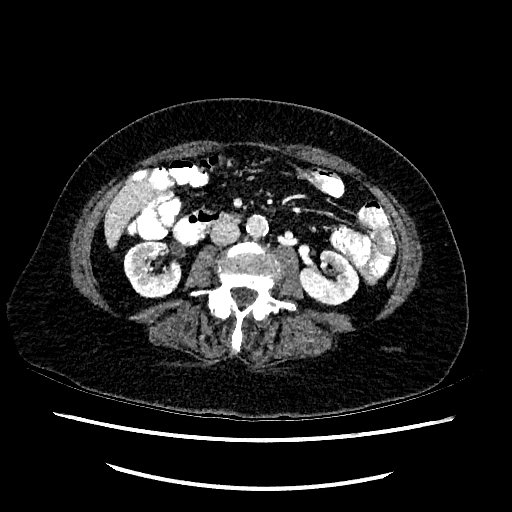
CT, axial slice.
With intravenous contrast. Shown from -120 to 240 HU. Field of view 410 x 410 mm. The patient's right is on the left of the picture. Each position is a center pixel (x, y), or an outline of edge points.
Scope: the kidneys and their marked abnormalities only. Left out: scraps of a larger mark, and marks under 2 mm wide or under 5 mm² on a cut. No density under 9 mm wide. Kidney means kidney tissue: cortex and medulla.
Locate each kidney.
Right kidney tissue: outline (144, 241) (155, 241) (163, 243) (168, 251) (165, 253) (163, 249) (161, 252) (161, 254) (152, 257) (148, 263) (148, 265) (152, 267) (158, 274) (162, 273) (169, 264) (178, 264) (181, 269) (181, 279) (174, 290) (169, 294) (155, 298) (149, 298) (140, 295) (134, 289) (125, 273) (124, 261) (126, 255) (133, 247) (141, 244). Left kidney tissue: outline (323, 251) (333, 251) (339, 253) (347, 259) (357, 273) (359, 279) (357, 291) (349, 300) (339, 305) (324, 304) (311, 297) (303, 288) (300, 281) (300, 273) (305, 268) (310, 268) (316, 271) (329, 280) (337, 280) (337, 276) (341, 273) (328, 262) (323, 262) (320, 259) (320, 255).
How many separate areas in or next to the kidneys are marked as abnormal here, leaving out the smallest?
None.
No focal abnormality is marked in either kidney on this image.